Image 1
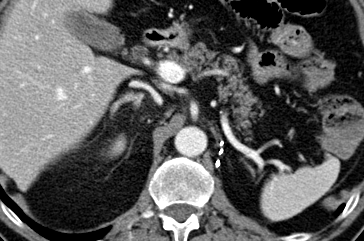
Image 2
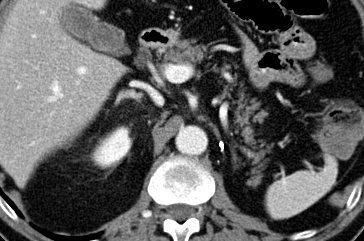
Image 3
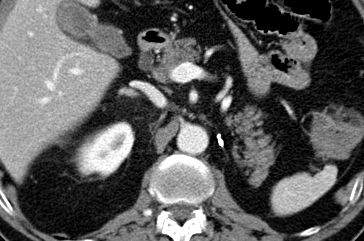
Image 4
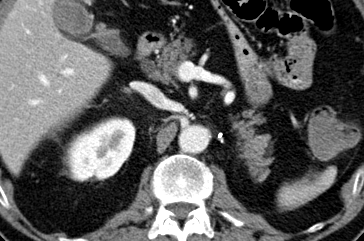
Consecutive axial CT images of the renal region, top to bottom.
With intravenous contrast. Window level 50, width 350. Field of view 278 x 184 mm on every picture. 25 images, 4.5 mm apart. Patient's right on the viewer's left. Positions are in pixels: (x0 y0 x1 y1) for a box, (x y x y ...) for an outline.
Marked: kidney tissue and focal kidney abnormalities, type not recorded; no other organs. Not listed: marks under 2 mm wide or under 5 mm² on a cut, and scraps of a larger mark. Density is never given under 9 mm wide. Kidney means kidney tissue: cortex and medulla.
Right kidney: first seen on image 1. On image 3, right kidney (76 122 135 176).
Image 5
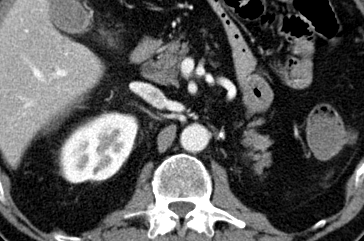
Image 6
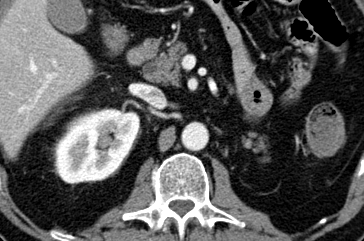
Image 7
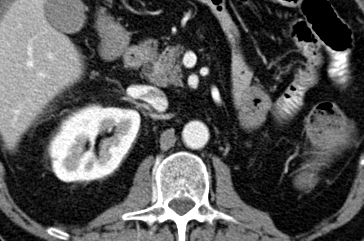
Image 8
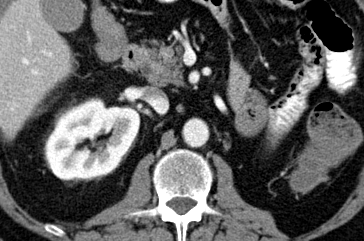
On image 6, right kidney (54 108 142 186). The right kidney has a focal lesion of 6 x 5 mm, posterior upper pole, on image 5 at (91 167 100 176). Focal lesion of the right kidney, lateral upper pole, 6 x 2 mm, on image 7 at (51 157 58 162).
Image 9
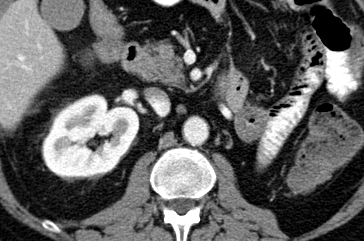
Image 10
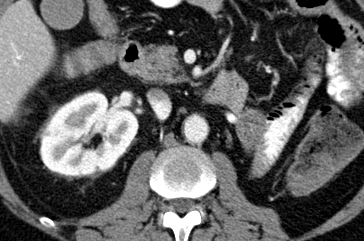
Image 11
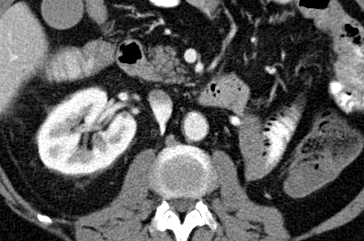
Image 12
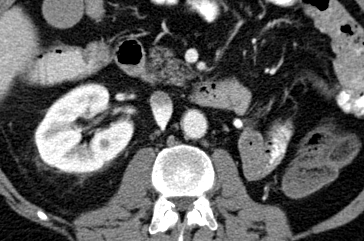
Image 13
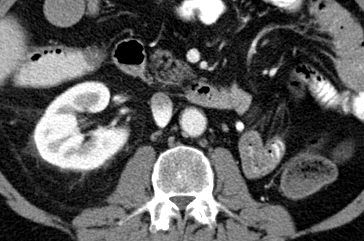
On image 9, right kidney (41 93 141 180). 5 x 5 mm focal lesion of the right kidney, posterior upper pole, on image 10 at (94 165 102 173). 6 x 5 mm focal lesion of the right kidney, medial mid portion, on image 11 at (121 110 129 119).
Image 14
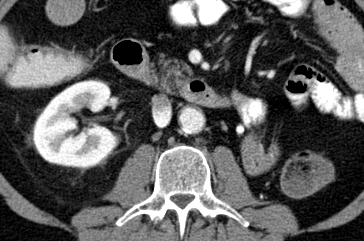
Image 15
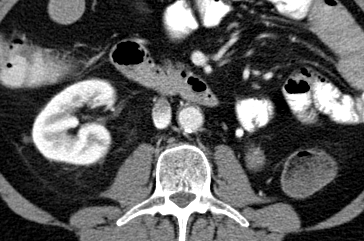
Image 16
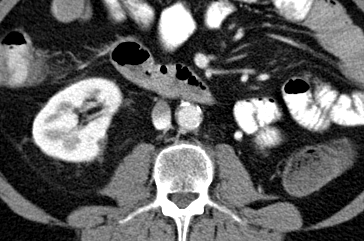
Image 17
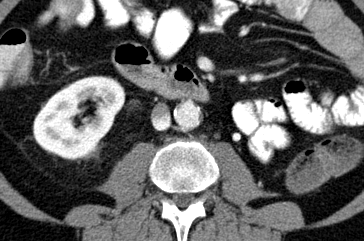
Image 15: right kidney (30 77 116 168). Focal lesion of the right kidney, posteromedial mid portion, 7 x 6 mm, on images 15 to 16, widest on image 16 at (95 138 107 148).
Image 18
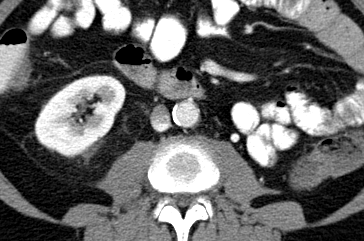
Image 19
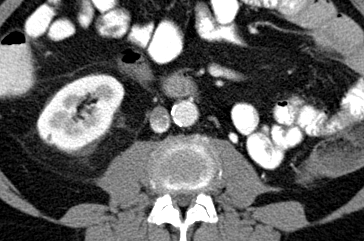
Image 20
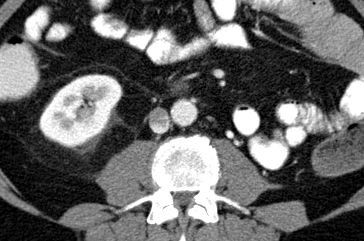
Image 18: right kidney (34 73 128 157). 6 x 3 mm focal lesion of the right kidney, posterolateral part, at the junction of the lower pole and mid portion, seen on image 19, (45 132 52 143).
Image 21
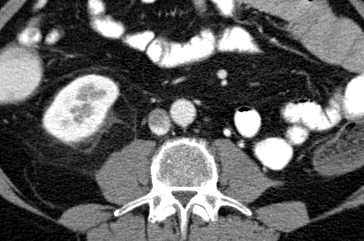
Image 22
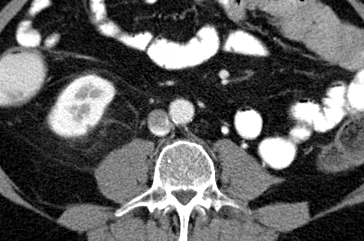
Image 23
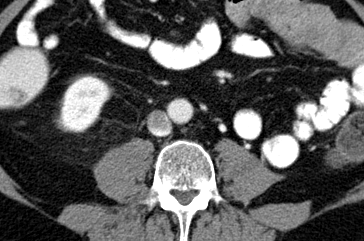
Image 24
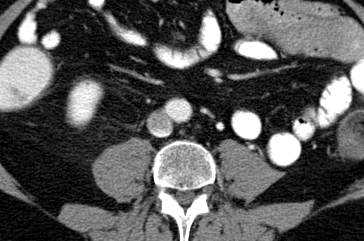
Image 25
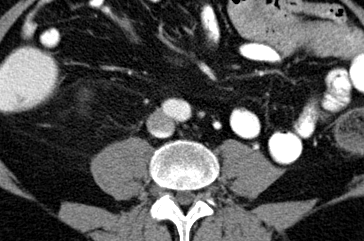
The right kidney has a focal lesion of 7 x 6 mm, posterior lower pole, seen on image 22, (85 123 92 130). Right kidney: last seen on image 24.
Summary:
The right kidney measures about 12 cm from pole to pole (tissue volume about 240 mL), with seven marked focal lesions seen on these images.
The left renal fossa holds no kidney.